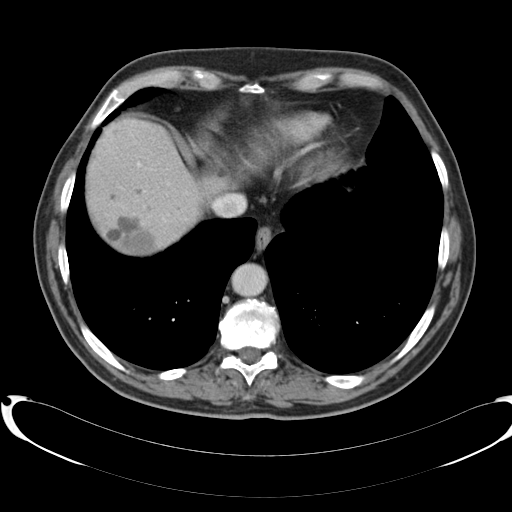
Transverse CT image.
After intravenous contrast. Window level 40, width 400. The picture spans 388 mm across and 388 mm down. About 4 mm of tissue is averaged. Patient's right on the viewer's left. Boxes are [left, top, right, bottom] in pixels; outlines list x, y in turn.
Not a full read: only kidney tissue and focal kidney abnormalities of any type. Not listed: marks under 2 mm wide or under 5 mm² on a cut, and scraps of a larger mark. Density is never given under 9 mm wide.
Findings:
The slice lies above the level of the kidneys, by about 8 cm; no kidney tissue is cut.